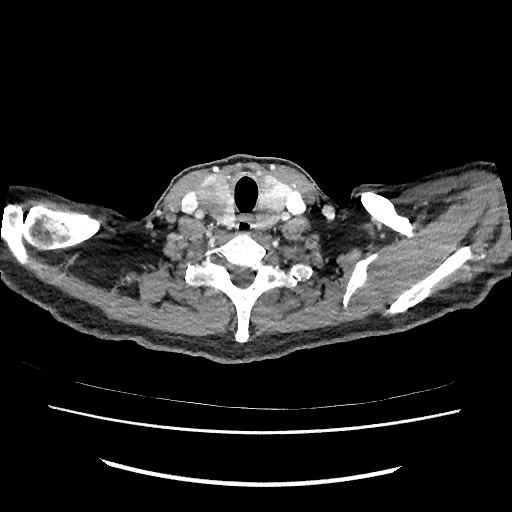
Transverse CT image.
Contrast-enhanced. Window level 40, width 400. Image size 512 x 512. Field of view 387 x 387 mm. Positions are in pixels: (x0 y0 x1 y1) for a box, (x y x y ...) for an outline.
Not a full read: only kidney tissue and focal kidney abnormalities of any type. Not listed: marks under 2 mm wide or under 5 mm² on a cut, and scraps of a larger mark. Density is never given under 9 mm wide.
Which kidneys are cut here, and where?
This slice is roughly 29 cm above the level of the kidney and shows no kidney.
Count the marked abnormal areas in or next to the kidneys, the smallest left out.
None.